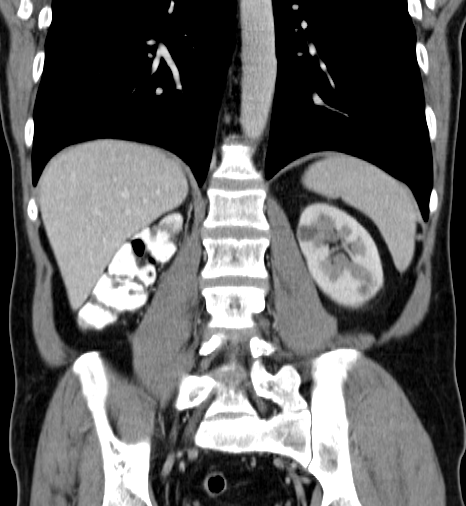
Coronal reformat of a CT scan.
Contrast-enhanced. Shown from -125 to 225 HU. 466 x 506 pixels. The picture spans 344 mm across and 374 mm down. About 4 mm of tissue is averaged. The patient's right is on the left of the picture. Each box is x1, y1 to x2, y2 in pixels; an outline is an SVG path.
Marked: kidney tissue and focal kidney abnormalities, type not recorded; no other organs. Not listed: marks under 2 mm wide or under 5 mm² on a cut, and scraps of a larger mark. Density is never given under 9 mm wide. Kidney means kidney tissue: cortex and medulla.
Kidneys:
The right kidney is not seen on this cut. Left kidney tissue: outline M313 203H325L334 209L341 210L362 226L368 232L376 244L378 255L380 257L383 269V281L379 291L370 301H367L361 305L356 306L343 305L330 297L313 280L299 241H312L317 237L319 233V229L313 224L311 226L299 227L304 210L309 209Z.
The left kidney has a focal abnormality of 17 x 13 mm, medial upper pole, outline M312 224L318 226L319 228L318 237L314 241L311 242L301 241L297 236V229L300 226H309Z; mean about 25 HU, hypodense to the adjacent parenchyma (90 HU). Left renal focal abnormality, at x1=358 y1=281 x2=372 y2=296; seen only at its margin on this cut.
Impression: two marked focal abnormalities on this image.